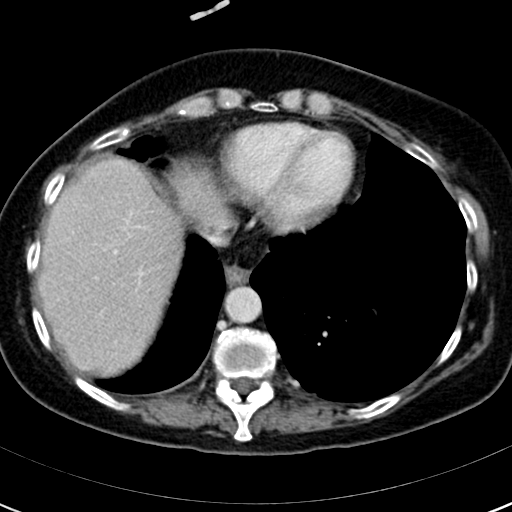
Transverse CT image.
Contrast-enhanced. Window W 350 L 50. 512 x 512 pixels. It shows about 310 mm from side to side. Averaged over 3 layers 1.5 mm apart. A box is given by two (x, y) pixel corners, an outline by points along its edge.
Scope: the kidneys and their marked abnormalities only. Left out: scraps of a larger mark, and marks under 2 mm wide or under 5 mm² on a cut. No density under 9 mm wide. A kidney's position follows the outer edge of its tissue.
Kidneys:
This slice is about 5 cm above the level of the kidneys and shows no kidney.